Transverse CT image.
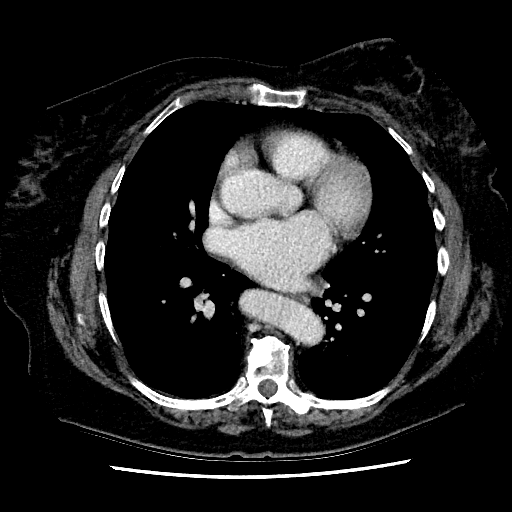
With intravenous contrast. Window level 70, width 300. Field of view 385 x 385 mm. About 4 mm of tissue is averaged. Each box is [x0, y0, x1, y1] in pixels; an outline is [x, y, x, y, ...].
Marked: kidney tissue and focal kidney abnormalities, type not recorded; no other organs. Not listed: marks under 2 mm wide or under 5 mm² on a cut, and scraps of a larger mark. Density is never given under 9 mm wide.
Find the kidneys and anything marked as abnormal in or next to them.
This slice is about 6 cm above the level of the kidneys and shows no kidney.